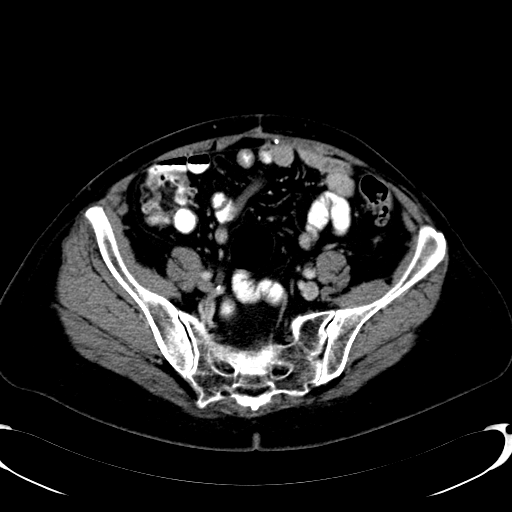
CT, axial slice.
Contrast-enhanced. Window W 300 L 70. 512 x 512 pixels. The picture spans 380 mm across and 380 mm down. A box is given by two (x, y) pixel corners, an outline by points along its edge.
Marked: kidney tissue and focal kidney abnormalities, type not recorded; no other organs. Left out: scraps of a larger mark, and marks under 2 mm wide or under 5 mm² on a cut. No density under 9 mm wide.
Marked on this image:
No kidney is on this slice, which lies about 8 cm below the level of the kidneys.